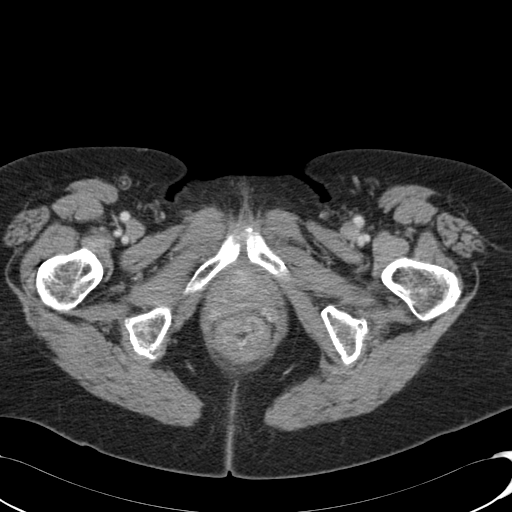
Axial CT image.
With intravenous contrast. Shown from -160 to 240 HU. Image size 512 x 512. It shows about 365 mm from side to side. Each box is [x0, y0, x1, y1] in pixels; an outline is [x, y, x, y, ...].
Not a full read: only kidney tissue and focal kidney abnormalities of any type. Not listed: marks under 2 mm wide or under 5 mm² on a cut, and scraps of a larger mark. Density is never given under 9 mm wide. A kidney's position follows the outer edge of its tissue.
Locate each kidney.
No kidney is on this slice, which lies roughly 18 cm below the level of the kidneys.
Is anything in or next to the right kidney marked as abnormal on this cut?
No.
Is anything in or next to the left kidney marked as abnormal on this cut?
No.